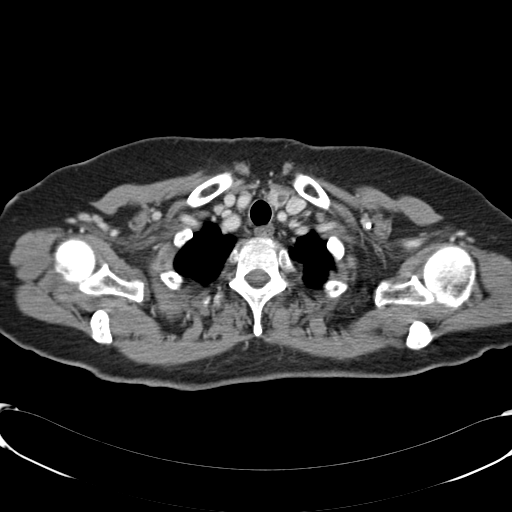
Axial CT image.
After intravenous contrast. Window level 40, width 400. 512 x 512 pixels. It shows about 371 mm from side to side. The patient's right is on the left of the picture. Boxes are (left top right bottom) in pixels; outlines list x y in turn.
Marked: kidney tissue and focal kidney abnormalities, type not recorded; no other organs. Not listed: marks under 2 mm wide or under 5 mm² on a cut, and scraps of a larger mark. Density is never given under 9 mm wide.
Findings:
The slice lies above the level of the kidneys, by roughly 23 cm; no kidney tissue is cut.